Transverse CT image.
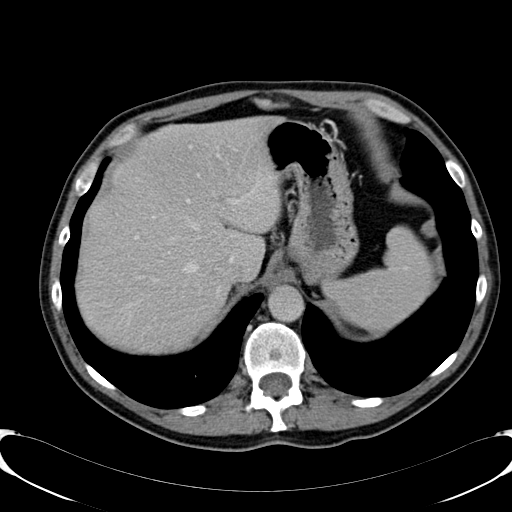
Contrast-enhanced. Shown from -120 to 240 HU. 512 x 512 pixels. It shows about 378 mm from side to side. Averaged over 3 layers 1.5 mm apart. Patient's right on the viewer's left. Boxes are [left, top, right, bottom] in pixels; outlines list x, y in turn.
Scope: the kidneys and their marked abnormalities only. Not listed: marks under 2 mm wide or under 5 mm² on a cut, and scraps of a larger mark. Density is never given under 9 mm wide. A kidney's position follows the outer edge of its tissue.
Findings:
No kidney is on this slice, which lies about 3 cm above the level of the kidney.